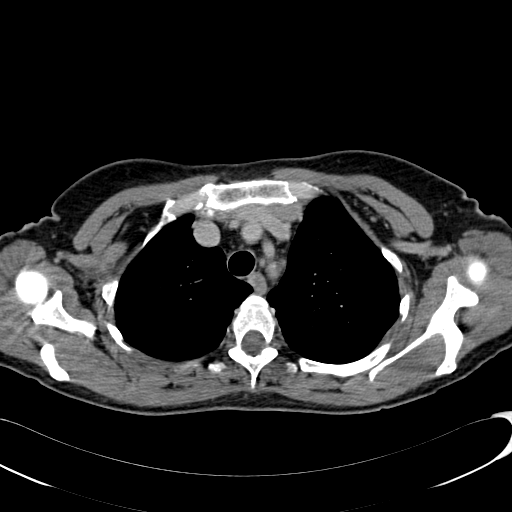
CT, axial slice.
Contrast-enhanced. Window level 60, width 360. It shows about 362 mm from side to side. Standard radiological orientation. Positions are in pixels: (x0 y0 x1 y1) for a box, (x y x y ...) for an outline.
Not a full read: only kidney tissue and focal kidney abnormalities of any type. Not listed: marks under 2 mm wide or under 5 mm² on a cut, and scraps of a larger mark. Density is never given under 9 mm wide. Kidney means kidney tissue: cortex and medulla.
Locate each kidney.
The slice lies above the level of the kidneys, by roughly 18 cm; no kidney tissue is cut.
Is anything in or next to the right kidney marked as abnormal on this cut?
No.
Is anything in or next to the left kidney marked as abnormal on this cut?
No.